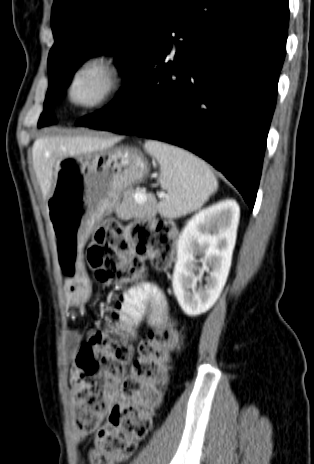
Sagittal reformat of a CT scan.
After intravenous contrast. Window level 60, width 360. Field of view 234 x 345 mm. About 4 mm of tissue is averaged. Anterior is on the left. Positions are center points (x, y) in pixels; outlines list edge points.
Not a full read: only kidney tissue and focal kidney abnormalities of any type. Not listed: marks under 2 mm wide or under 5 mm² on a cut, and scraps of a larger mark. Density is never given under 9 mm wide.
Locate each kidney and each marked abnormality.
Left kidney tissue: outline (226, 199) (235, 200) (240, 208) (237, 236) (235, 238) (229, 275) (227, 277) (225, 286) (213, 307) (199, 316) (188, 316) (181, 308) (175, 296) (173, 288) (173, 274) (177, 258) (177, 241) (184, 226) (196, 213) (206, 207) (209, 207) (215, 203) (218, 203).
No lesion is recorded in the left kidney on this cut.